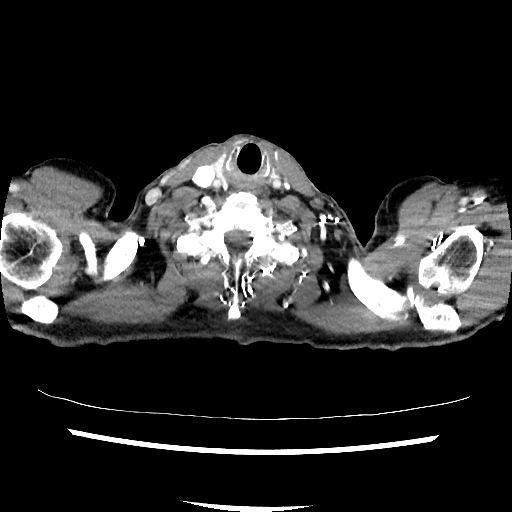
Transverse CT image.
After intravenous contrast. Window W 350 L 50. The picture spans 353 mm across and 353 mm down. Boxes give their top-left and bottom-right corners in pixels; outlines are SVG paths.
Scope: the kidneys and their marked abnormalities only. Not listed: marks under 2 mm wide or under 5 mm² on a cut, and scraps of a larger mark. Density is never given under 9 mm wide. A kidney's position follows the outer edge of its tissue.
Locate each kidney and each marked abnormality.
The slice lies above the level of the kidneys, by about 26 cm; no kidney tissue is cut.